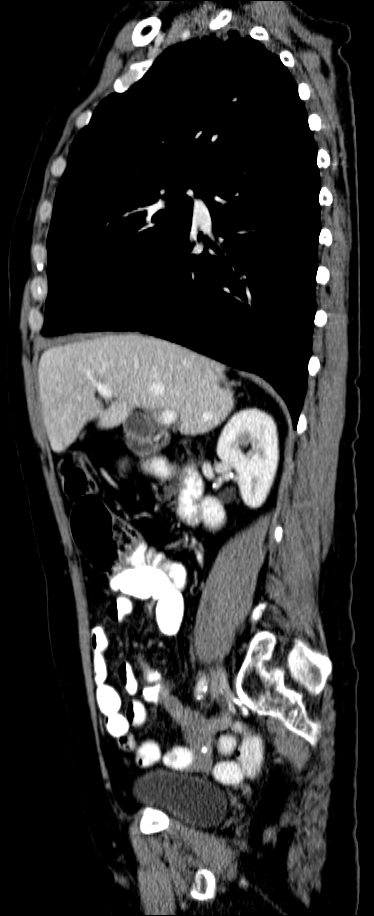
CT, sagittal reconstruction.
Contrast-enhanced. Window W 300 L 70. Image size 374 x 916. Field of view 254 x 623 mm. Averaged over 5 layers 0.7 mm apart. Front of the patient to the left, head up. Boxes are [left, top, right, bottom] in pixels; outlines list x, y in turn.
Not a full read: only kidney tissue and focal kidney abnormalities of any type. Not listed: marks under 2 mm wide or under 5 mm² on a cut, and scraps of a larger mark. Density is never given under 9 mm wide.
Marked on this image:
Right kidney tissue: in two parts, outline [208, 495, 212, 495, 219, 500, 223, 504, 223, 507, 225, 510, 224, 515, 225, 517, 223, 524, 216, 529, 211, 529, 205, 523, 202, 517, 202, 504] and outline [251, 406, 255, 406, 272, 417, 277, 428, 279, 446, 279, 460, 276, 469, 276, 478, 263, 504, 257, 508, 250, 508, 245, 504, 242, 497, 242, 491, 237, 474, 230, 464, 224, 463, 217, 452, 218, 440, 222, 429, 227, 422, 238, 411, 242, 411].
No focal abnormality is marked in the right kidney on this image.